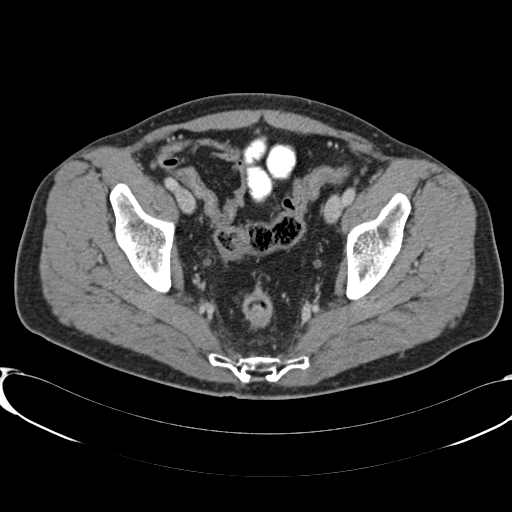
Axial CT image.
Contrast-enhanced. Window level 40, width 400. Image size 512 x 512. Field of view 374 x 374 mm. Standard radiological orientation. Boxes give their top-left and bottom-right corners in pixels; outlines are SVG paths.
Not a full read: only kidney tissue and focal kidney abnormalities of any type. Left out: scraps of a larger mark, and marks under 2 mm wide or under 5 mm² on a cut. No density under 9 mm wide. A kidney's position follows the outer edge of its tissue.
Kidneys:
This slice is roughly 15 cm below the level of the kidneys and shows no kidney.